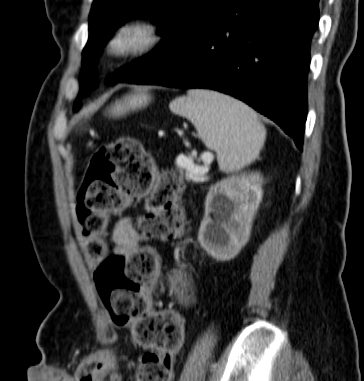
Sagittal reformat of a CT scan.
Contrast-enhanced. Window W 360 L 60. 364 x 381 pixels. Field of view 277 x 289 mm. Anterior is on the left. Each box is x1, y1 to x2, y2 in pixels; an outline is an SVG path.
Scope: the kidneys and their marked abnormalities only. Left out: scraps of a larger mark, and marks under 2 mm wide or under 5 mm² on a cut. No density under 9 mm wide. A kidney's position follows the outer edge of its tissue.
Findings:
The left renal parenchyma is at x1=196 y1=170 x2=265 y2=263.
The left kidney shows no marked lesion here.